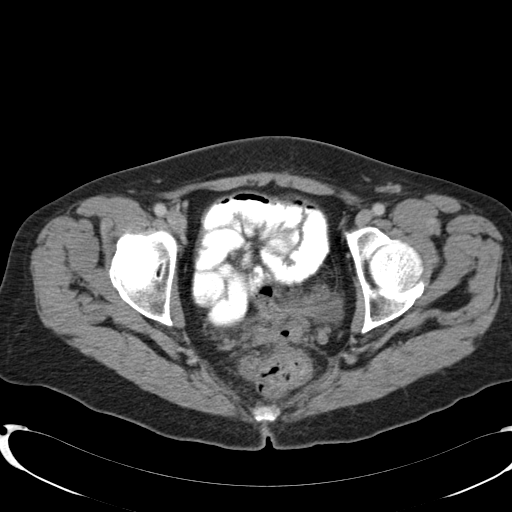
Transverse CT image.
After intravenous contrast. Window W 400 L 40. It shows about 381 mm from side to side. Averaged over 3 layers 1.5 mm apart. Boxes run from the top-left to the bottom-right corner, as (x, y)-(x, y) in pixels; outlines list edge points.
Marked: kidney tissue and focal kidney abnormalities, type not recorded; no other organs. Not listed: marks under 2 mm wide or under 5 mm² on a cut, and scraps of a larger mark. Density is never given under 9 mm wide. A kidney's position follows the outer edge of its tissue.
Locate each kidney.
The slice lies below the level of the kidneys, by roughly 14 cm; no kidney tissue is cut.
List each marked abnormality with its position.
None.